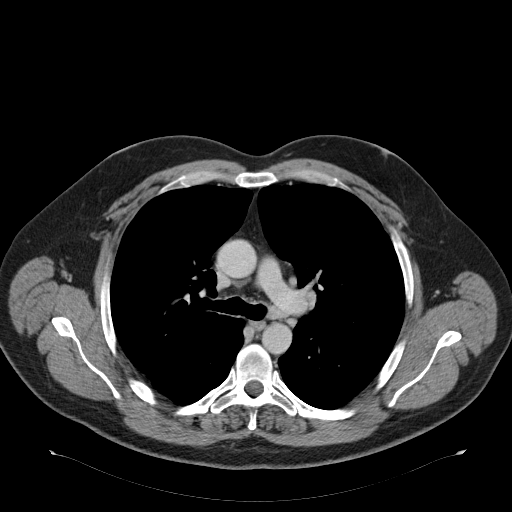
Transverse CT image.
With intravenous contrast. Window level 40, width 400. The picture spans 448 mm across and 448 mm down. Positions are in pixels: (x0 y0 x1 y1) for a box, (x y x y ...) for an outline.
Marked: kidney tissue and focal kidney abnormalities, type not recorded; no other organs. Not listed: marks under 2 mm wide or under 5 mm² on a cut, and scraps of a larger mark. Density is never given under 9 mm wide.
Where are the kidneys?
No kidney is on this slice, which lies roughly 18 cm above the level of the kidneys.
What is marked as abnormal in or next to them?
None.